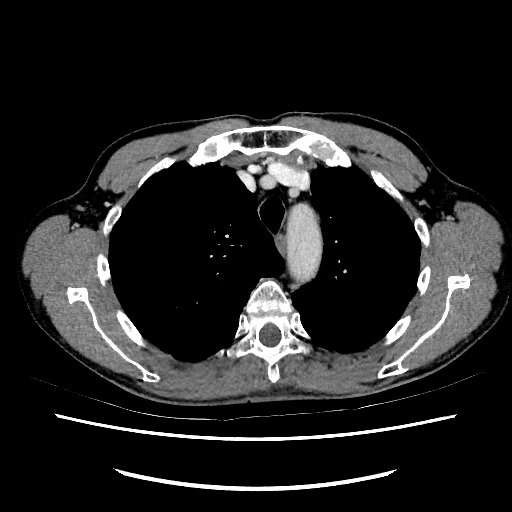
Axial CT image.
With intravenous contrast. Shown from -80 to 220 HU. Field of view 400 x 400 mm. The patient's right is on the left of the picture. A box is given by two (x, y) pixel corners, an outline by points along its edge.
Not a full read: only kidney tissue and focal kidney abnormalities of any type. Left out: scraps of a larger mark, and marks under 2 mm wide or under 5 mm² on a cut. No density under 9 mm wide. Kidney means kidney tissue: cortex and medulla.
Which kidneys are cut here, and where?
No kidney is on this slice, which lies roughly 21 cm above the level of the kidneys.
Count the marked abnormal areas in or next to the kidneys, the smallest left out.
None.